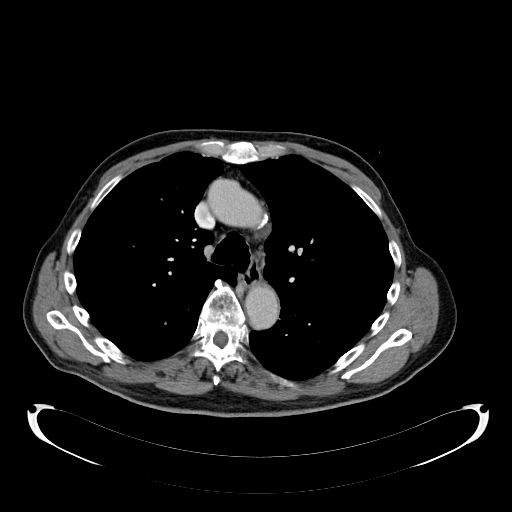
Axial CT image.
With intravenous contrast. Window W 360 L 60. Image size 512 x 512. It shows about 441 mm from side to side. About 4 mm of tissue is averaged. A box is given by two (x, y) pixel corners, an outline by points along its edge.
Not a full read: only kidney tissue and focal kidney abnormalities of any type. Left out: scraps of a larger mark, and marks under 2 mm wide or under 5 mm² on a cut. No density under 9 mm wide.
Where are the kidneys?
This slice is about 17 cm above the level of the kidneys and shows no kidney.
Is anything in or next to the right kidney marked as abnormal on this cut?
No.
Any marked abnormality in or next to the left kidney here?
No.